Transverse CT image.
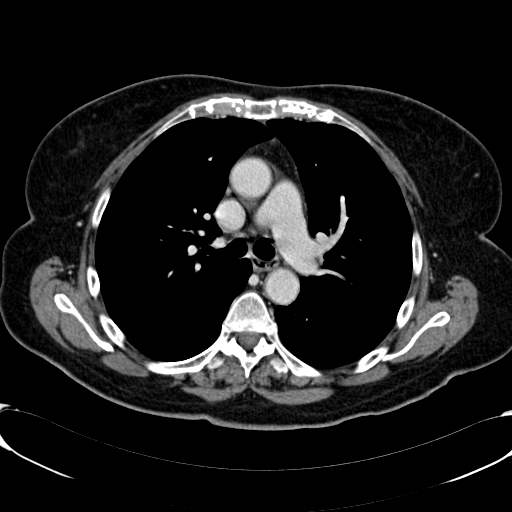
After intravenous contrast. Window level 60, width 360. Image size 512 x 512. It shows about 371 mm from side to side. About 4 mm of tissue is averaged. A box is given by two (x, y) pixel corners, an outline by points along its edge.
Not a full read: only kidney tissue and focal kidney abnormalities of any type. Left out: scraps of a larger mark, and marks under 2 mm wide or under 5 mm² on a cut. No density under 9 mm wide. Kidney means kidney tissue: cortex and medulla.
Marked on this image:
This slice is about 14 cm above the level of the kidneys and shows no kidney.